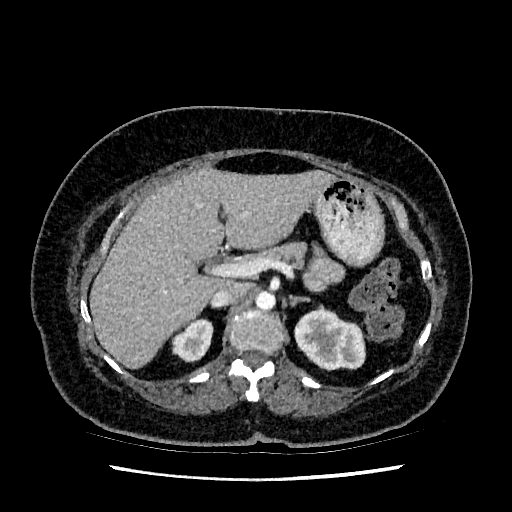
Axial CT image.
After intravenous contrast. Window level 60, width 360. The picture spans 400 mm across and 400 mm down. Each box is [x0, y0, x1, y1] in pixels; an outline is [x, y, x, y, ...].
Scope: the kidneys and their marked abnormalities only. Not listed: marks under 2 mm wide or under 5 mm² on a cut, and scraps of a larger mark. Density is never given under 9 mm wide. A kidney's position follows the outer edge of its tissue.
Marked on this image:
Right kidney tissue: outline [200, 320, 209, 321, 212, 326, 210, 346, 207, 349, 205, 355, 200, 360, 183, 360, 181, 357, 175, 355, 173, 352, 173, 339, 178, 334, 182, 333, 187, 328, 187, 326, 194, 323, 195, 321], cut through its upper pole. Left kidney tissue: outline [317, 310, 333, 312, 337, 315, 339, 319, 346, 321, 350, 324, 356, 324, 360, 328, 362, 338, 364, 339, 365, 360, 362, 363, 362, 365, 359, 366, 357, 369, 343, 369, 342, 367, 340, 367, 339, 369, 326, 370, 323, 367, 316, 365, 313, 361, 311, 361, 306, 354, 298, 347, 296, 342, 296, 336, 294, 335, 294, 330, 296, 329, 298, 321, 303, 316, 309, 314, 312, 311], cut through its upper pole.
No focal abnormality is marked in either kidney on this image.